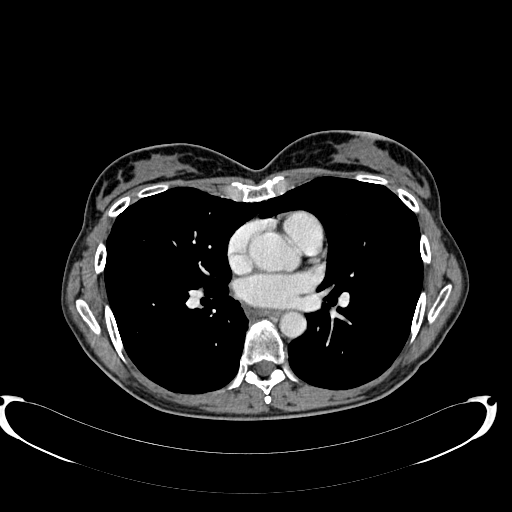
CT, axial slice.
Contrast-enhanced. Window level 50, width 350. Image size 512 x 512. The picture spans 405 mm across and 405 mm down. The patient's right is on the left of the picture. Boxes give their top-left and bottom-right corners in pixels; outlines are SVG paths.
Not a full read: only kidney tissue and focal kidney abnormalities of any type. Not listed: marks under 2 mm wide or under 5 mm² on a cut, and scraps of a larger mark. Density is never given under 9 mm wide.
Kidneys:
The slice lies above the level of the kidney, by roughly 12 cm; no kidney tissue is cut.